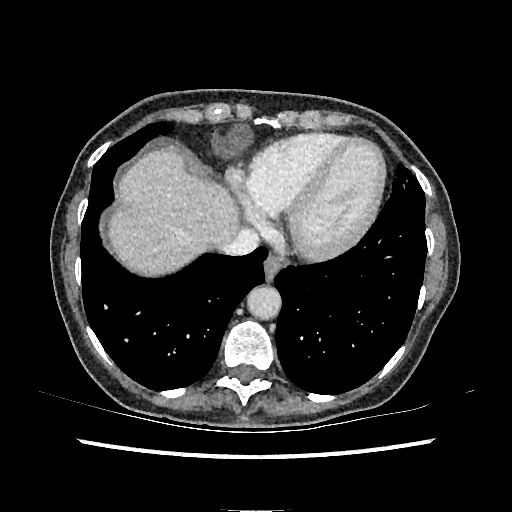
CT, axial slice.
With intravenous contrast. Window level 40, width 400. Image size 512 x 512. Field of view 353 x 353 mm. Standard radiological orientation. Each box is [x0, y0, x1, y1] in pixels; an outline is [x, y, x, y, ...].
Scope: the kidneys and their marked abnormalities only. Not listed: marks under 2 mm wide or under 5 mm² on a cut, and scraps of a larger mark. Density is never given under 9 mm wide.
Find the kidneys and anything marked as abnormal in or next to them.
The slice lies above the level of the kidneys, by roughly 6 cm; no kidney tissue is cut.